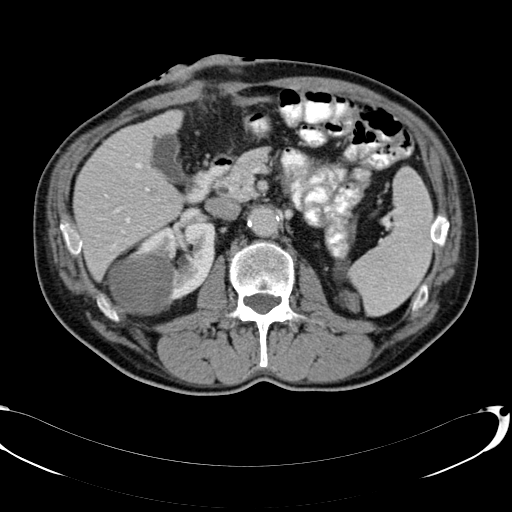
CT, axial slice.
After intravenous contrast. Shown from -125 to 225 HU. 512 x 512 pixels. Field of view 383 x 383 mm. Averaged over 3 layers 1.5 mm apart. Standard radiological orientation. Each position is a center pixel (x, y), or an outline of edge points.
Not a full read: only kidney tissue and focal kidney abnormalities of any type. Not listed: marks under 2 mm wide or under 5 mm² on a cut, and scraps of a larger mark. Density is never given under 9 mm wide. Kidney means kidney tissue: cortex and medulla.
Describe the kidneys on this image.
Right kidney tissue: outline (197, 221) (206, 221) (213, 223) (215, 230) (214, 261) (211, 264) (209, 273) (207, 274) (205, 281) (197, 289) (183, 295) (182, 297) (173, 298) (171, 302) (167, 303) (171, 294) (171, 289) (173, 285) (175, 272) (174, 267) (181, 266) (183, 262) (186, 261) (187, 258) (194, 253) (193, 248) (187, 247) (184, 250) (177, 250) (174, 257) (171, 260) (162, 253) (152, 253) (138, 259) (134, 259) (134, 256) (132, 253) (139, 249) (143, 242) (145, 242) (152, 235) (158, 233) (160, 230) (166, 229) (167, 227) (173, 229) (175, 226) (182, 233) (187, 228) (188, 225). No left kidney on this image.
51 x 46 mm abnormality of the right kidney, posterolateral part, outline (151, 253) (165, 254) (170, 259) (175, 269) (171, 295) (164, 307) (158, 311) (150, 313) (131, 311) (122, 306) (113, 297) (108, 283) (110, 272) (109, 267) (124, 260) (131, 254) (134, 255) (133, 257) (135, 259) (137, 259); mean about 35 HU, hypodense to the adjacent parenchyma (100 HU).